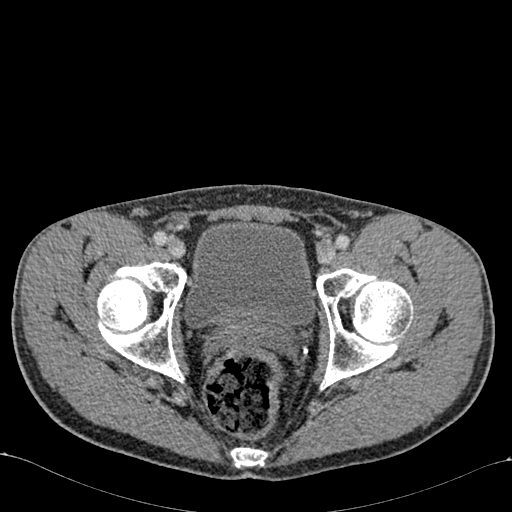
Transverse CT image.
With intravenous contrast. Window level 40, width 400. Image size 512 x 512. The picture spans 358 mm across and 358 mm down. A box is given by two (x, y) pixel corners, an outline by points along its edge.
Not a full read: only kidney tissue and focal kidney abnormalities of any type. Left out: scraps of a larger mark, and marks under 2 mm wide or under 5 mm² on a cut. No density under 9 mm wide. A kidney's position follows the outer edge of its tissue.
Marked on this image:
No kidney is on this slice, which lies roughly 16 cm below the level of the kidney.